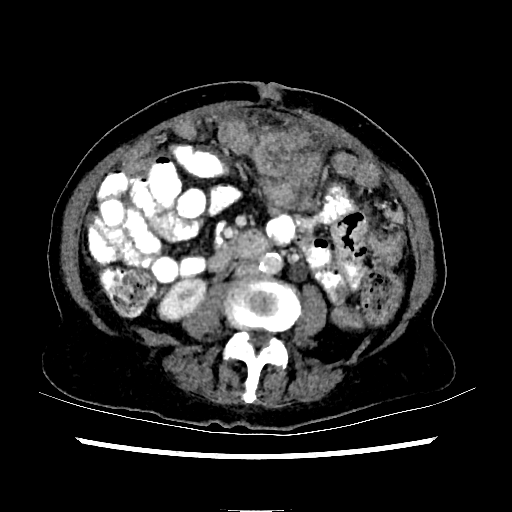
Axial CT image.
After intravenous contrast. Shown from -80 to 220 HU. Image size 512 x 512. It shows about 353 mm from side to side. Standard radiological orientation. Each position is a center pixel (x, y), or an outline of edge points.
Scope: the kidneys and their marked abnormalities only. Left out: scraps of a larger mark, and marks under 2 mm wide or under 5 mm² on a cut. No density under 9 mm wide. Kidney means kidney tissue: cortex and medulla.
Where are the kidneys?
Right kidney tissue: outline (190, 280) (201, 280) (204, 282) (205, 292) (203, 295) (203, 299) (188, 314) (186, 314) (183, 317) (176, 320) (168, 320) (163, 318) (160, 314) (159, 308) (166, 293) (180, 281), cut through its lower third. The left kidney is not seen on this cut.
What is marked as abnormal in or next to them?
No focal lesion is recorded in the right kidney on this cut.